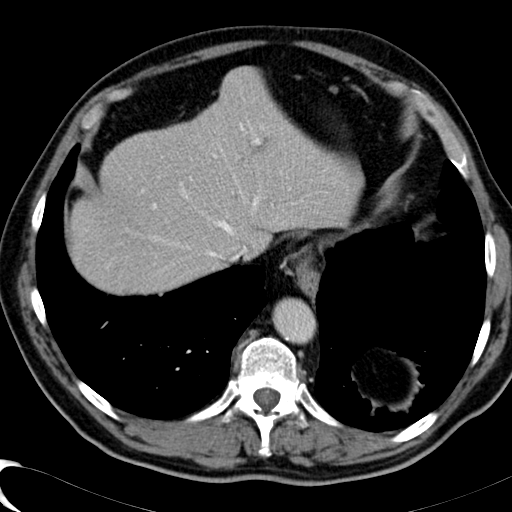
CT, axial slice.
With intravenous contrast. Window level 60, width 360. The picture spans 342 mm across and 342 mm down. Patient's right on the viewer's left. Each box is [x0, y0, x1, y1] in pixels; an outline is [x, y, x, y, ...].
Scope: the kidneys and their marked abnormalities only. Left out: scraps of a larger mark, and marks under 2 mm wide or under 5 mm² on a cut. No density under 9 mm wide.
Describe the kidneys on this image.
The slice lies above the level of the kidneys, by about 5 cm; no kidney tissue is cut.